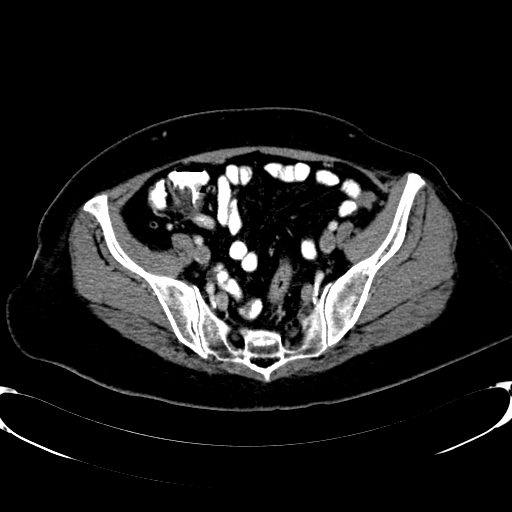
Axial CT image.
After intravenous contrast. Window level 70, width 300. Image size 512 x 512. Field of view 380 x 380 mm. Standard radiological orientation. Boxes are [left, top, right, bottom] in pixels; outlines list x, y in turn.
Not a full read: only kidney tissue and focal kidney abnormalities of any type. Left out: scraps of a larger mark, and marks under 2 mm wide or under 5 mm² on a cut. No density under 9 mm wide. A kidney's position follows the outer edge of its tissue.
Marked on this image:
No kidney is on this slice, which lies about 8 cm below the level of the kidney.